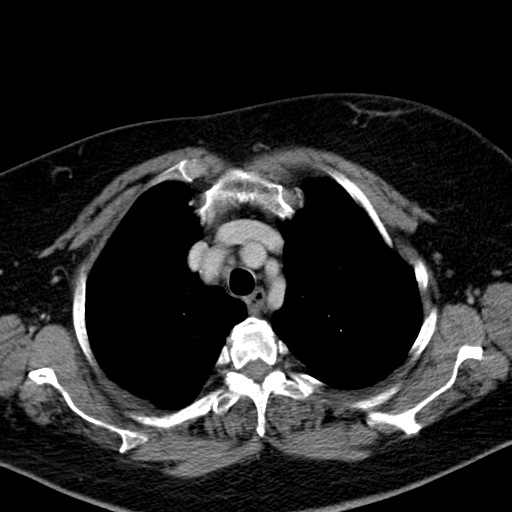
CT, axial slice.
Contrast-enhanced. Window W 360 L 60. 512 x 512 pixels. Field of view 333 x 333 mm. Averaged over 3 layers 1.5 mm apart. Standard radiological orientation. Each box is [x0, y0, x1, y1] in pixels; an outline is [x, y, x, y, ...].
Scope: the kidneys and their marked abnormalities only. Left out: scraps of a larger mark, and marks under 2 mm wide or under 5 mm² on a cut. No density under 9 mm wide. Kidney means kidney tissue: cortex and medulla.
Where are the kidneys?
No kidney is on this slice, which lies roughly 20 cm above the level of the kidneys.
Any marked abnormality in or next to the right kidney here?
No.
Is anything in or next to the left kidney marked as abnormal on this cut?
No.